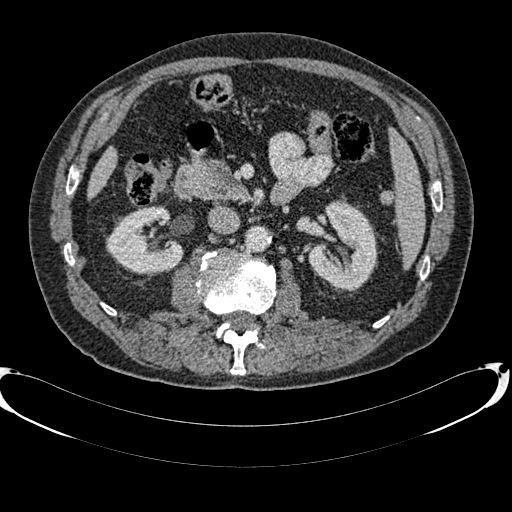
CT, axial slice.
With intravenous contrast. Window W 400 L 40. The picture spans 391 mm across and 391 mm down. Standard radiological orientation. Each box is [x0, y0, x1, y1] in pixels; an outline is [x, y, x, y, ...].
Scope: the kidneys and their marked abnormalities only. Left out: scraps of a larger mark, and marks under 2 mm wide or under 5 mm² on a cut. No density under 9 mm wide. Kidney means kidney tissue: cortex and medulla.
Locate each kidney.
The right renal parenchyma is at [105, 205, 184, 277]; the slice crosses its mid portion. Left kidney [307, 200, 379, 293].
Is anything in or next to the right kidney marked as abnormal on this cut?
No. No focal abnormality is recorded in the right kidney on this cut.
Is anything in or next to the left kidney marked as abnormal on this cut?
No. No focal abnormality is recorded in the left kidney on this cut.